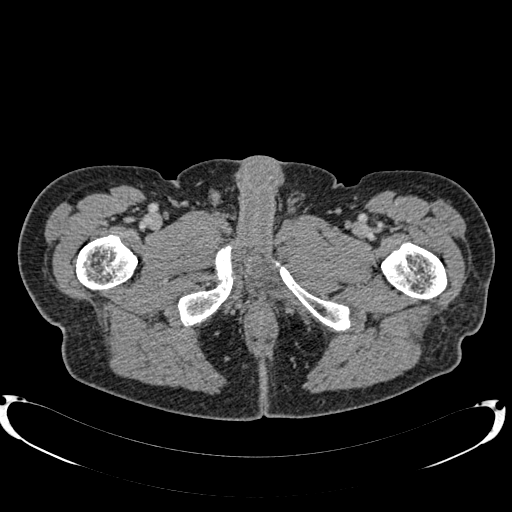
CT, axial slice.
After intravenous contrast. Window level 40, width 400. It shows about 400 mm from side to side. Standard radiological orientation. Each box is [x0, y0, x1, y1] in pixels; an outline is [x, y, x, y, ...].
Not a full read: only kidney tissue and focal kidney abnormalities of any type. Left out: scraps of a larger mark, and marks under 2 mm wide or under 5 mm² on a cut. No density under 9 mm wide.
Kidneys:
The slice lies below the level of the kidneys, by roughly 23 cm; no kidney tissue is cut.